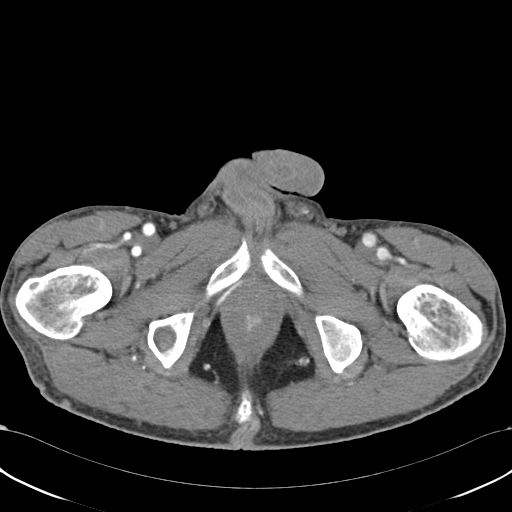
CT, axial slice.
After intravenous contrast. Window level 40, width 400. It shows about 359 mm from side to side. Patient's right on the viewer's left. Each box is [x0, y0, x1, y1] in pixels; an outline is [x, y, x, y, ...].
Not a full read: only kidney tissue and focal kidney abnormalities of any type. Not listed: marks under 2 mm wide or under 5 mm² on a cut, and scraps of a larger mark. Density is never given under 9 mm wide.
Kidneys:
The slice lies below the level of the kidney, by roughly 20 cm; no kidney tissue is cut.